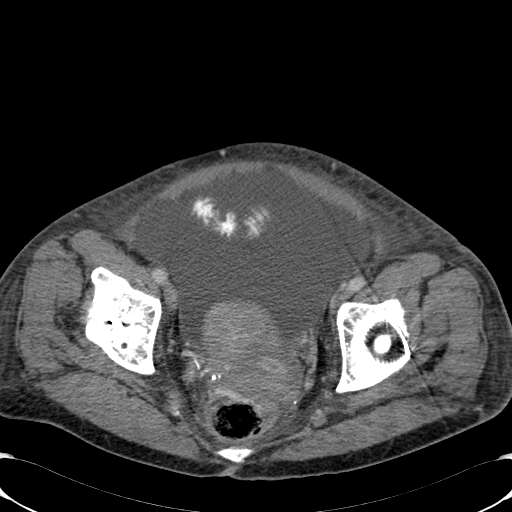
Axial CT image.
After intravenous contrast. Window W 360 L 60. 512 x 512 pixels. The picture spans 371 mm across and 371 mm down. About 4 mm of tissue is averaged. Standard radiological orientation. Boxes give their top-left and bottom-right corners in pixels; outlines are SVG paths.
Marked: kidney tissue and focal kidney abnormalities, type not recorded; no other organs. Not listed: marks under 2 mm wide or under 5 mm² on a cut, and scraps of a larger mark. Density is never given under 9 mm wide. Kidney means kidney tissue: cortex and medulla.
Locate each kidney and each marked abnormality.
No kidney is on this slice, which lies roughly 13 cm below the level of the kidneys.